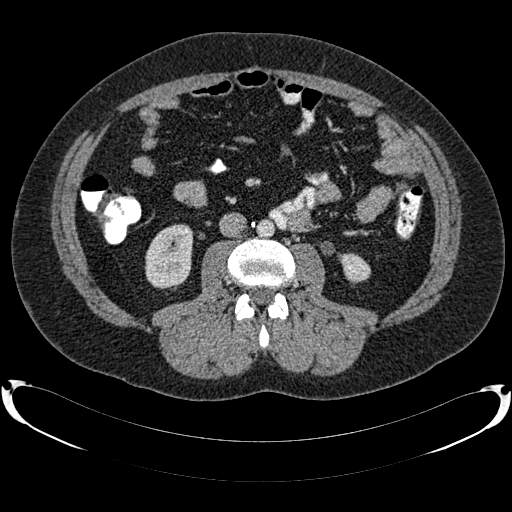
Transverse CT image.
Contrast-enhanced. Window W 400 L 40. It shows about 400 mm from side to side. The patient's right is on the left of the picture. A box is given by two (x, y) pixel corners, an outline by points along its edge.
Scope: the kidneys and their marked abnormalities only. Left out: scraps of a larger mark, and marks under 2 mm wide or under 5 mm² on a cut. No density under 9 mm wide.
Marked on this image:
Right kidney tissue: outline (173, 225) (186, 225) (191, 229) (191, 269) (189, 270) (188, 276) (183, 283) (176, 285) (175, 287) (159, 288) (152, 284) (147, 278) (147, 251) (157, 234); the slice crosses its lower third. Left kidney tissue: outline (346, 253) (352, 253) (353, 255) (357, 255) (359, 257) (361, 257) (370, 266) (369, 279) (365, 280) (364, 282) (353, 283) (347, 278) (346, 274) (344, 273) (342, 262) (340, 261) (340, 257) (342, 255) (345, 255), at the level of its lower third.
No focal abnormality is marked in either kidney on this image.